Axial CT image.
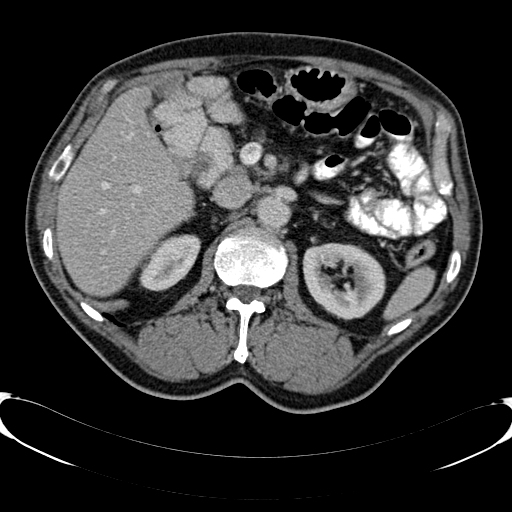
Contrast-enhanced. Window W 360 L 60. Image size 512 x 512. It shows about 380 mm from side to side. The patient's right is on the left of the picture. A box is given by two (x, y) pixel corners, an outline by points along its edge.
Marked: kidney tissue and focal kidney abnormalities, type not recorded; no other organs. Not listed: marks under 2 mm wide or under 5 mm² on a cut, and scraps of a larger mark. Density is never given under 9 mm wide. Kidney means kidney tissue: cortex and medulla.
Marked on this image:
Right kidney (138, 233)-(202, 292), at the level of its upper pole. Left kidney (301, 242)-(386, 321).
No focal abnormality is marked in either kidney on this image.